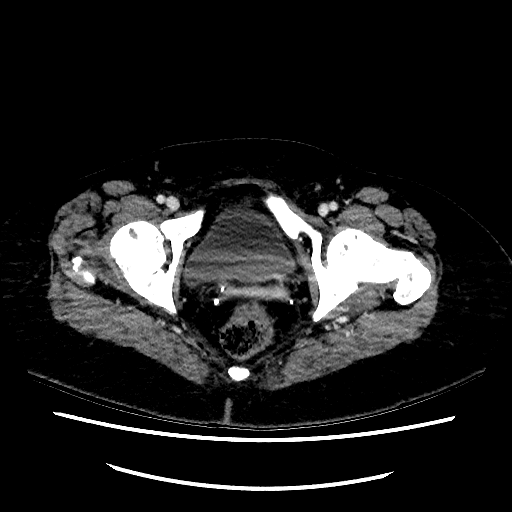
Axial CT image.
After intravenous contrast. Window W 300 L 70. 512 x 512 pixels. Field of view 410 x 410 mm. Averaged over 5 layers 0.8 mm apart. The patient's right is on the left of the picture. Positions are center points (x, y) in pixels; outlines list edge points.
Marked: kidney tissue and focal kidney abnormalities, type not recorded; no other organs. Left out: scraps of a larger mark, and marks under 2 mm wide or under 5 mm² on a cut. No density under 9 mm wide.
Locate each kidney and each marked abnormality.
The slice lies below the level of the kidneys, by about 13 cm; no kidney tissue is cut.